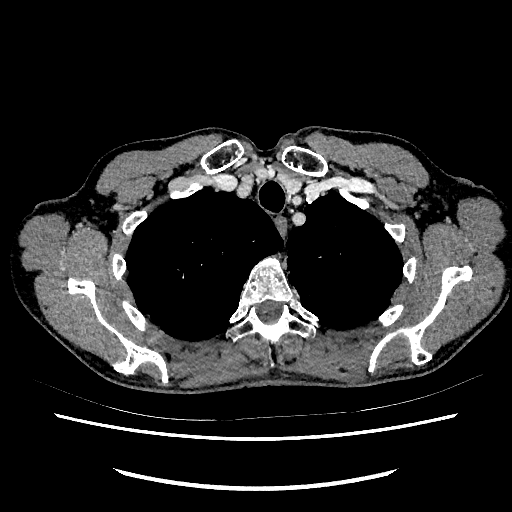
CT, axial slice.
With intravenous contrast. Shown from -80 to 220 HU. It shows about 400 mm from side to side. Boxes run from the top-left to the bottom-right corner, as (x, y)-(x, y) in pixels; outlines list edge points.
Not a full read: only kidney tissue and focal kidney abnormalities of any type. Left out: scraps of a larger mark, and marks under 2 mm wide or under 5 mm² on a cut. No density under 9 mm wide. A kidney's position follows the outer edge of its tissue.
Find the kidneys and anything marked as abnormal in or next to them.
The slice lies above the level of the kidneys, by roughly 24 cm; no kidney tissue is cut.